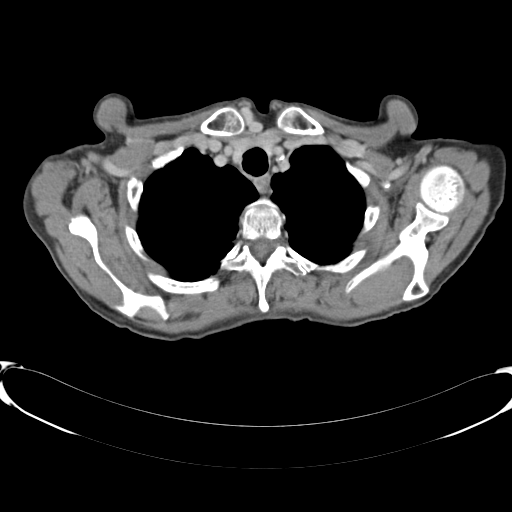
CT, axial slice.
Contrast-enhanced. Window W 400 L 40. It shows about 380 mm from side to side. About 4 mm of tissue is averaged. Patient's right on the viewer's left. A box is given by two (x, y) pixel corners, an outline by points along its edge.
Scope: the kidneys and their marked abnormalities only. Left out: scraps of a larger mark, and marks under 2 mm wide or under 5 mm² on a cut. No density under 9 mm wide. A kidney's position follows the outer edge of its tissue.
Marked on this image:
No kidney is on this slice, which lies about 21 cm above the level of the kidneys.